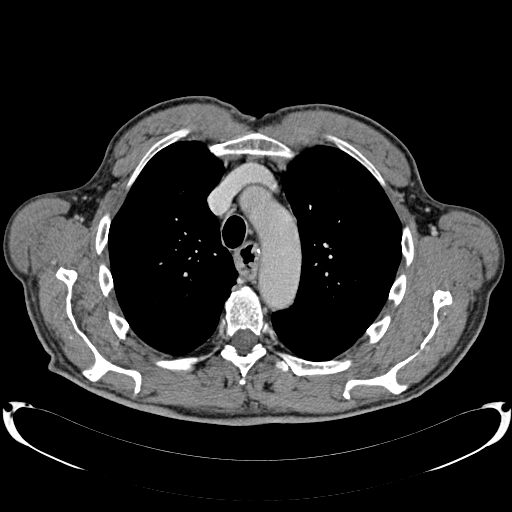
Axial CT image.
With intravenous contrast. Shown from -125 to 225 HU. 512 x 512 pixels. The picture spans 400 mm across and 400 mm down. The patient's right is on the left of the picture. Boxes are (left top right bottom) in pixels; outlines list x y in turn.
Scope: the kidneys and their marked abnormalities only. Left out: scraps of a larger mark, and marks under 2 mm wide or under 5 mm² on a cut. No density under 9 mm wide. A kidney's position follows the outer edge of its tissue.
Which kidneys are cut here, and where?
This slice is about 15 cm above the level of the kidneys and shows no kidney.
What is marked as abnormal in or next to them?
None.